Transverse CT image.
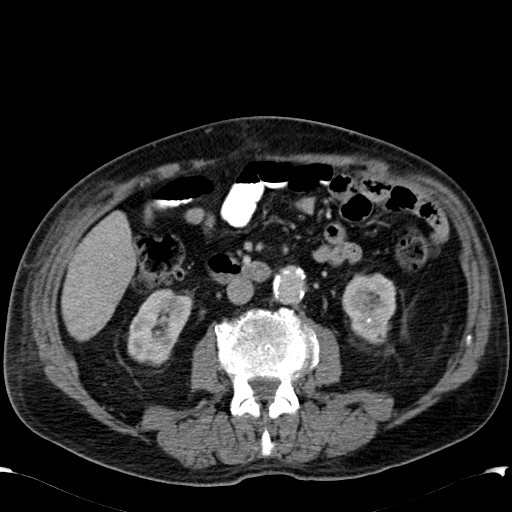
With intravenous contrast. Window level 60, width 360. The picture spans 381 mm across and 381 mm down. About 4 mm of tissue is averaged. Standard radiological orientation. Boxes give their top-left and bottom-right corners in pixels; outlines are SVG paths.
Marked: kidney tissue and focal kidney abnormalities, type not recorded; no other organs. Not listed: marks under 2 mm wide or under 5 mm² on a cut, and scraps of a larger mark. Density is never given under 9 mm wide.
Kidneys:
The right renal parenchyma is at x1=125 y1=287 x2=194 y2=366, cut through its lower pole. The left renal parenchyma is at x1=340 y1=272 x2=398 y2=346, at the level of its lower pole.
[{"finding": "focal lesion", "kidney": "left", "notes": "under 5 mm on this cut", "location": "x1=376 y1=334 x2=384 y2=341"}]